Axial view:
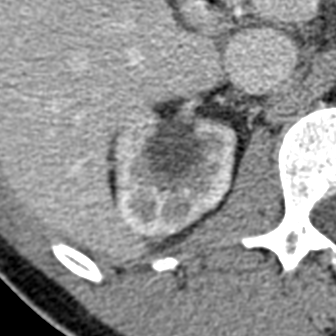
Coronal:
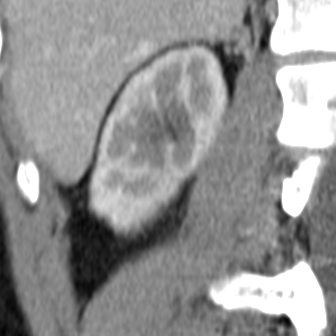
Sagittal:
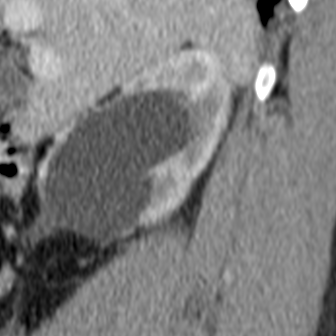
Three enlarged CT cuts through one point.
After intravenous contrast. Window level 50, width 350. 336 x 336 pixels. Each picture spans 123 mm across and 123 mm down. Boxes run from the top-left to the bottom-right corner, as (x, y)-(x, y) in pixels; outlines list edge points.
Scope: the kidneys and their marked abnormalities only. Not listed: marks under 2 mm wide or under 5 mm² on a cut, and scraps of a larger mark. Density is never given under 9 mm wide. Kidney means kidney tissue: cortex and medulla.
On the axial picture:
Right kidney tissue: (113, 111)-(238, 239), cut through its upper third.
No focal abnormality is marked in the right kidney on this image.
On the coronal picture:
The right renal parenchyma is at (89, 44)-(228, 236).
The right kidney shows no marked focal abnormality here.
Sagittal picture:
Right kidney (119, 47)-(236, 229).
No focal abnormality is marked in the right kidney on this image.